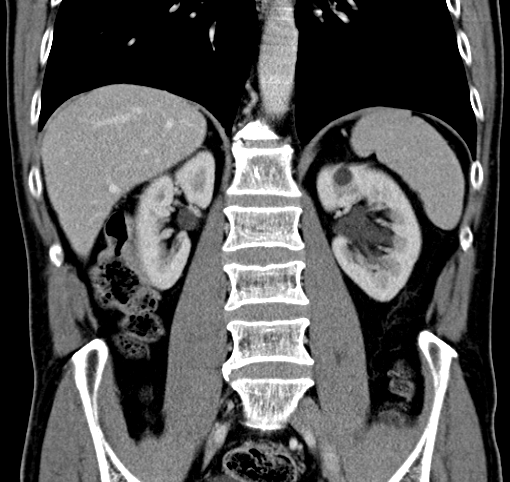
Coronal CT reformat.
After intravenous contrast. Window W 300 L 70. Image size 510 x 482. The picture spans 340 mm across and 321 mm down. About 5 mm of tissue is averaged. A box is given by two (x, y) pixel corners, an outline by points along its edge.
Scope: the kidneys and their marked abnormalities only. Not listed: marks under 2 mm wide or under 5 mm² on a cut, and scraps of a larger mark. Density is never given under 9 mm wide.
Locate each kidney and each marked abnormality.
The right renal parenchyma is at (134, 149)-(217, 293). Left kidney tissue: outline (330, 165) (342, 166) (335, 174) (335, 180) (340, 185) (344, 185) (352, 180) (351, 174) (346, 167) (348, 165) (361, 165) (373, 169) (378, 169) (394, 180) (411, 205) (420, 231) (420, 252) (409, 279) (404, 287) (390, 301) (380, 302) (370, 297) (342, 269) (332, 249) (334, 238) (339, 235) (345, 237) (381, 236) (383, 237) (380, 240) (370, 241) (360, 238) (355, 239) (351, 242) (350, 245) (352, 249) (358, 253) (372, 258) (378, 258) (385, 251) (384, 247) (388, 245) (392, 234) (385, 228) (377, 227) (374, 220) (376, 218) (384, 217) (387, 213) (366, 213) (368, 207) (368, 201) (365, 198) (363, 198) (353, 203) (351, 206) (340, 210) (328, 210) (320, 201) (317, 190) (317, 178) (321, 170) (324, 167).
- The left kidney has a lesion of 12 by 12 mm, medial upper third, at (334, 166)-(353, 186); about 5 HU inside, close to water in density, darker than the nearby kidney tissue (about 120 HU).
No focal abnormality is marked in the right kidney on this image.